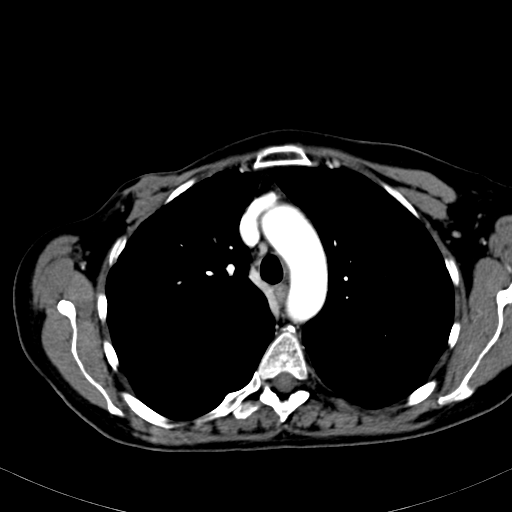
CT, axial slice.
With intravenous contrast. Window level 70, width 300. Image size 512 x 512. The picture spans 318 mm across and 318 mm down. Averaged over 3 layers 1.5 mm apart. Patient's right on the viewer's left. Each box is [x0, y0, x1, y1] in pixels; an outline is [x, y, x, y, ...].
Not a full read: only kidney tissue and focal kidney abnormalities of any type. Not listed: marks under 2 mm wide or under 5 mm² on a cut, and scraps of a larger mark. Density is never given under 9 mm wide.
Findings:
This slice is roughly 18 cm above the level of the kidneys and shows no kidney.